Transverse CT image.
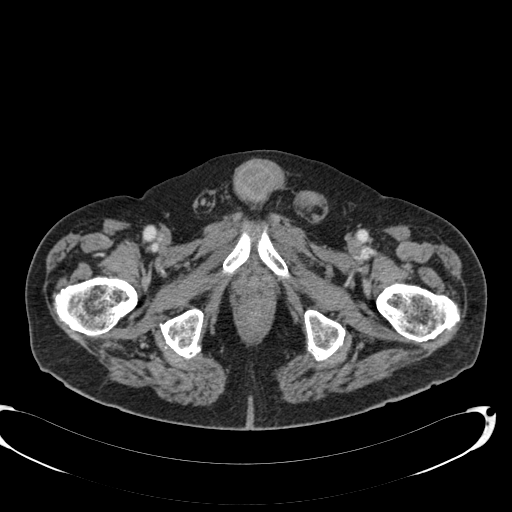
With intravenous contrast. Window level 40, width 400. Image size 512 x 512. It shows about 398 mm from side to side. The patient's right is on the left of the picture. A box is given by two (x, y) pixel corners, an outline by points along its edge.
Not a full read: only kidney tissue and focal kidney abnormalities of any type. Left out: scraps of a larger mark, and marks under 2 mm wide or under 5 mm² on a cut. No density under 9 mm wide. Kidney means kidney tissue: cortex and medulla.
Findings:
The slice lies below the level of the kidneys, by roughly 23 cm; no kidney tissue is cut.